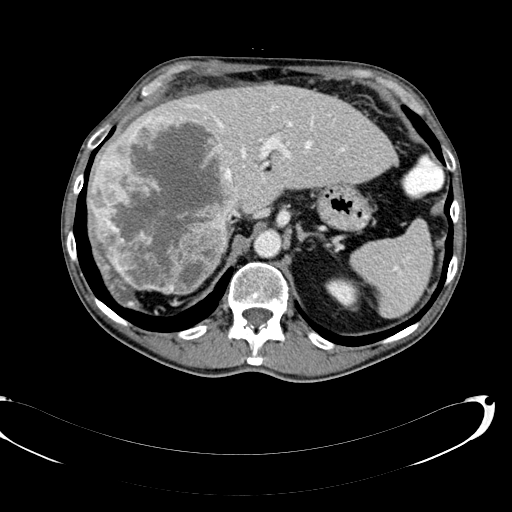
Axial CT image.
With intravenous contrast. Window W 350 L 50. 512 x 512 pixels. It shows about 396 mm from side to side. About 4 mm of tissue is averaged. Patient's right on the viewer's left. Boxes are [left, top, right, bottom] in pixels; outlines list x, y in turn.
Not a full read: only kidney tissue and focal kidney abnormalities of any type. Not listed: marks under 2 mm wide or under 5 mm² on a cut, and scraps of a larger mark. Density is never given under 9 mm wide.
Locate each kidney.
No right kidney on this image. Left kidney [324, 277, 360, 310]; the slice crosses its upper pole.
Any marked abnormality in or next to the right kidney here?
No.
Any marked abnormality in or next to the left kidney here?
No. No focal abnormality is marked in the left kidney on this image.